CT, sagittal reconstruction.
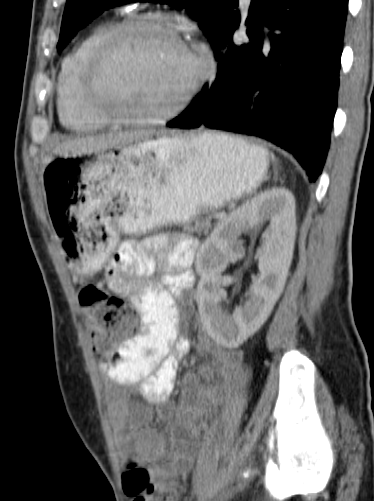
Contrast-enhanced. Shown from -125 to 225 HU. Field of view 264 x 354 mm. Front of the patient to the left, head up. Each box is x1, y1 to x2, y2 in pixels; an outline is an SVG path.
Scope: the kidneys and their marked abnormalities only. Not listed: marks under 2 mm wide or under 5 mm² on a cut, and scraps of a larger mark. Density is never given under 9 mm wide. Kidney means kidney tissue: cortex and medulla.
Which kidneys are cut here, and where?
The left renal parenchyma is at x1=192 y1=185 x2=298 y2=350.
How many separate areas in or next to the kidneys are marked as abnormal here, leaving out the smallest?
None to list on this cut.